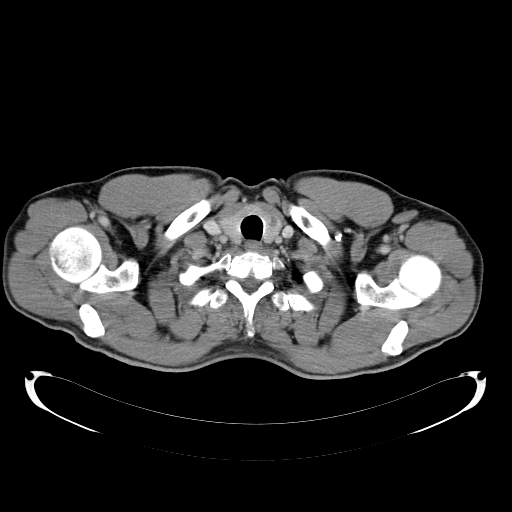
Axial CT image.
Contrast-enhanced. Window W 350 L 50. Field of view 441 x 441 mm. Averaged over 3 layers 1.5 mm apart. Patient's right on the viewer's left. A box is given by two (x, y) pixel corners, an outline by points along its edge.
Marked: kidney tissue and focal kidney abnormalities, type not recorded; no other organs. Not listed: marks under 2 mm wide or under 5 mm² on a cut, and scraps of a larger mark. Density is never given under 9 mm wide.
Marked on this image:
This slice is about 29 cm above the level of the kidneys and shows no kidney.